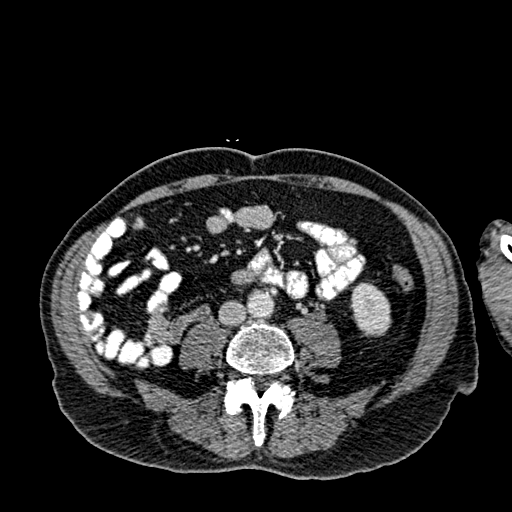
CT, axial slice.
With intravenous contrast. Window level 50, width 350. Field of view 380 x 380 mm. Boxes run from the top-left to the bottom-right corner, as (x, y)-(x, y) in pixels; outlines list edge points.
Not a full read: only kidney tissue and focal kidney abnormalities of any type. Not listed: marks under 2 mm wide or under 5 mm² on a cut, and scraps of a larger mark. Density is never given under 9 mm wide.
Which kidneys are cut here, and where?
No right kidney on this image. Left kidney tissue: outline (360, 283) (373, 284) (383, 292) (388, 300) (389, 310) (391, 311) (391, 314) (389, 315) (391, 315) (391, 325) (389, 326) (388, 330) (385, 332) (384, 335) (366, 335) (362, 333) (362, 331) (357, 325) (356, 320) (354, 319) (352, 307) (353, 288), cut through its lower third.
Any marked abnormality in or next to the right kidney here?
No.
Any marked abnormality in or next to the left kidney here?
No. The left kidney shows no marked abnormality here.